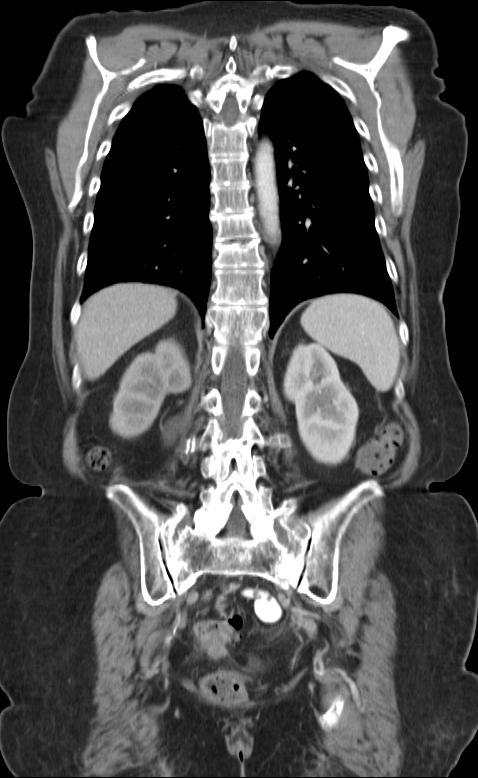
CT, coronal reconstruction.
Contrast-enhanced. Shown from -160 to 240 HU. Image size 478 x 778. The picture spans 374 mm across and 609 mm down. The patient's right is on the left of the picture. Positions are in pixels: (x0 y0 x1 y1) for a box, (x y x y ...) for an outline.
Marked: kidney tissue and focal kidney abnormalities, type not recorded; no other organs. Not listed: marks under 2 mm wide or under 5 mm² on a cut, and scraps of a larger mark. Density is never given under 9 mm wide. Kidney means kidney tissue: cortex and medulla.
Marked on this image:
The right renal parenchyma is at (110 339 193 439). The left renal parenchyma is at (283 341 361 466).
No focal abnormality is marked in either kidney on this image.